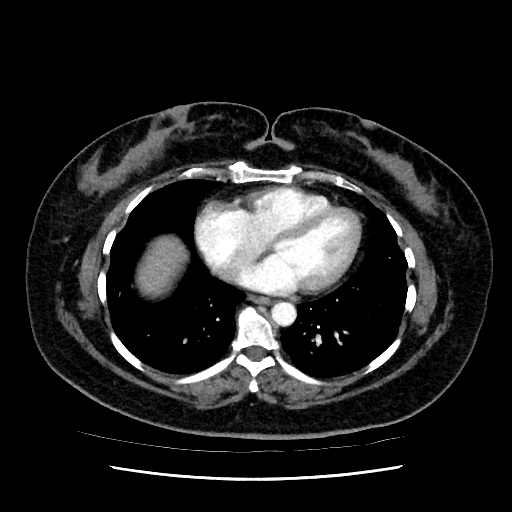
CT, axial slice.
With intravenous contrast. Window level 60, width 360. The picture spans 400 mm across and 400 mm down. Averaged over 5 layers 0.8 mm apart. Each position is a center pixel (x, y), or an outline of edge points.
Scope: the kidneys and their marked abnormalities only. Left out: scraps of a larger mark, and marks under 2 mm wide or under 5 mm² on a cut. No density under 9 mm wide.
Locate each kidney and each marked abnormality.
No kidney is on this slice, which lies about 8 cm above the level of the kidneys.